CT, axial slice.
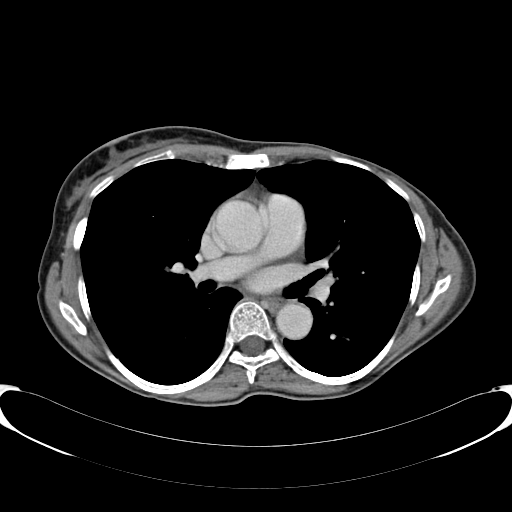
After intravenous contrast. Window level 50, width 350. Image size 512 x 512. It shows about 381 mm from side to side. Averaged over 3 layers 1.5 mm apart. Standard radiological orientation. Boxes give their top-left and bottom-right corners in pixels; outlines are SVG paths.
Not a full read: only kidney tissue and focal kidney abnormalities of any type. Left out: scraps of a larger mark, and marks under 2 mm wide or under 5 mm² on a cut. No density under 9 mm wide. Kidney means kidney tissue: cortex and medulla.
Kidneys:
This slice is roughly 12 cm above the level of the kidneys and shows no kidney.